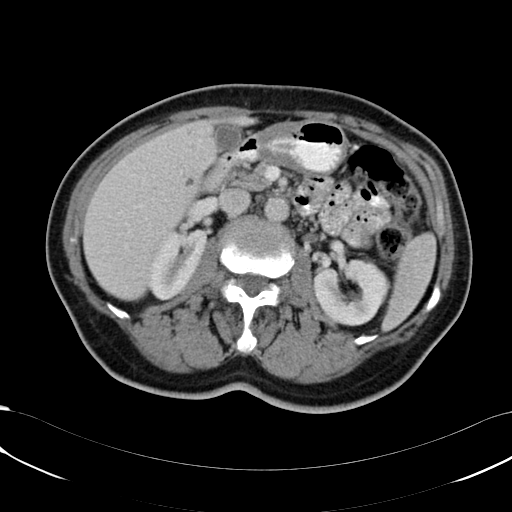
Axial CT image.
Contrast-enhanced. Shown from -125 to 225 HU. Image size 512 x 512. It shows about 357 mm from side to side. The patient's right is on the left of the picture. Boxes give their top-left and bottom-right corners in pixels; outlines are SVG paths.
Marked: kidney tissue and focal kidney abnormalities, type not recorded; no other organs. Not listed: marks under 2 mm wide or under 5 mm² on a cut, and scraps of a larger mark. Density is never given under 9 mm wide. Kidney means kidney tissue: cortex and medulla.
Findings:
The right renal parenchyma is at x1=147 y1=229 x2=209 y2=302, at the level of its upper pole. The left renal parenchyma is at x1=313 y1=258 x2=389 y2=328, at the level of its upper pole.
The right kidney shows no marked abnormality here.